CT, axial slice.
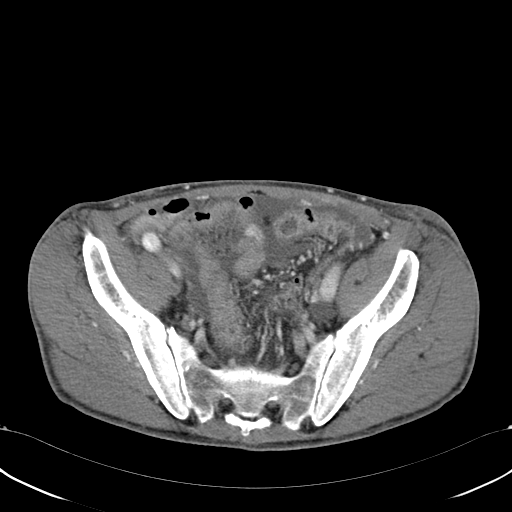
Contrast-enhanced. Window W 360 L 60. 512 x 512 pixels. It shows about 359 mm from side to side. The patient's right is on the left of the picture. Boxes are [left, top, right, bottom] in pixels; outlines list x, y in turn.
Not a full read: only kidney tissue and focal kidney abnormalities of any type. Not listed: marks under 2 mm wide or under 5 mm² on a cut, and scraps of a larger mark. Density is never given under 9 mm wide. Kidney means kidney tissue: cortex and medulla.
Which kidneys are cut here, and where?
This slice is about 9 cm below the level of the kidney and shows no kidney.
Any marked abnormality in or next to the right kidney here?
No.
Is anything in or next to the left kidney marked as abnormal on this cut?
No.